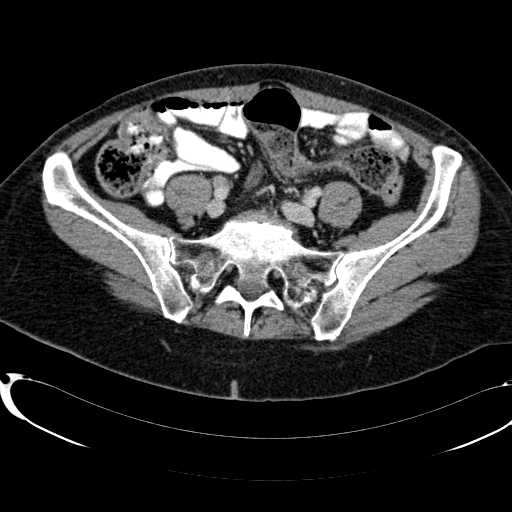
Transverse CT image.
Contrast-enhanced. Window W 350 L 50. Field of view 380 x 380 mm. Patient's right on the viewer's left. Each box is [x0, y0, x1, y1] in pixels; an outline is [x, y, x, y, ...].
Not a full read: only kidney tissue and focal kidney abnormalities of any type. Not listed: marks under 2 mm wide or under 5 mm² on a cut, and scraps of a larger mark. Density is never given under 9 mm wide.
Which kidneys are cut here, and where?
The slice lies below the level of the kidneys, by roughly 3 cm; no kidney tissue is cut.
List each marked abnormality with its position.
None.